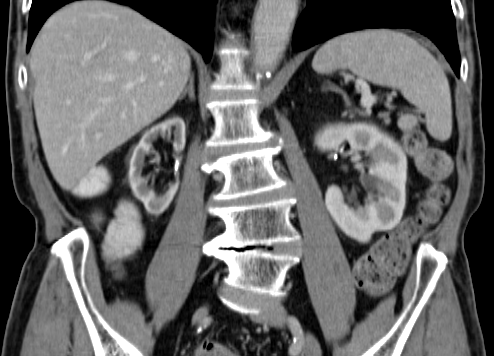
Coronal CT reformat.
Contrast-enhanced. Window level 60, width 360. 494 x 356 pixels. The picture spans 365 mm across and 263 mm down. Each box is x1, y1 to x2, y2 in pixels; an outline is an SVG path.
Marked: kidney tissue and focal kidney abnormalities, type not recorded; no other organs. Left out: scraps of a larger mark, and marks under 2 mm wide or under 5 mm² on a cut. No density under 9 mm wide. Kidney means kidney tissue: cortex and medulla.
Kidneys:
The right renal parenchyma is at x1=127 y1=114 x2=188 y2=217. Left kidney tissue: x1=313 y1=120 x2=409 y2=244.
No focal abnormality is marked in either kidney on this image.